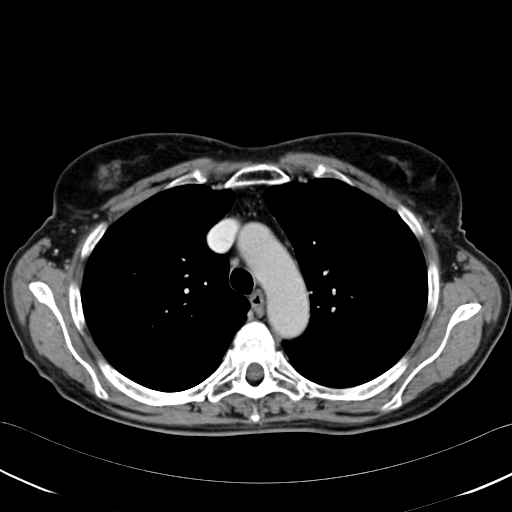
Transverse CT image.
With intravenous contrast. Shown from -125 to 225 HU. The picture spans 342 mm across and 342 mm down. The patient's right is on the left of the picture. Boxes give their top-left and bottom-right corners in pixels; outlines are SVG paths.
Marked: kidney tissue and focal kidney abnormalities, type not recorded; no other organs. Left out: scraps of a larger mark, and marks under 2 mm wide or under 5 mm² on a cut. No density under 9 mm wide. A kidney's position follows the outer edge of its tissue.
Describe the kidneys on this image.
This slice is roughly 19 cm above the level of the kidneys and shows no kidney.